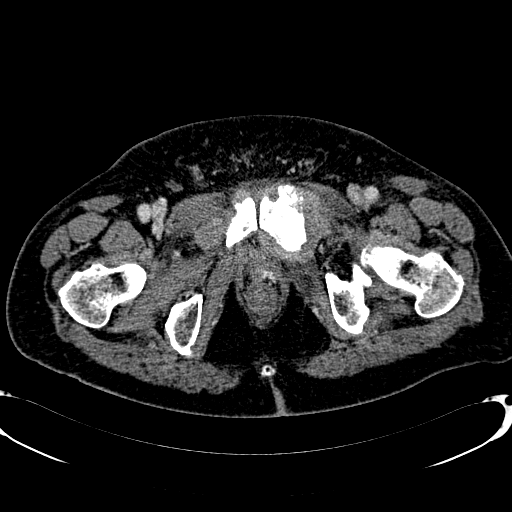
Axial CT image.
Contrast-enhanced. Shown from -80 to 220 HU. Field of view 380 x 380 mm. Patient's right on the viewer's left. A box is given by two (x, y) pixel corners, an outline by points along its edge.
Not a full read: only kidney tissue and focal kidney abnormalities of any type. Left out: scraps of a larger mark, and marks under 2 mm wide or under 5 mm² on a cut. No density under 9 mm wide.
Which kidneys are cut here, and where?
This slice is about 20 cm below the level of the kidneys and shows no kidney.
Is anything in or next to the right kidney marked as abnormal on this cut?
No.
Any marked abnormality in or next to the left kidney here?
No.